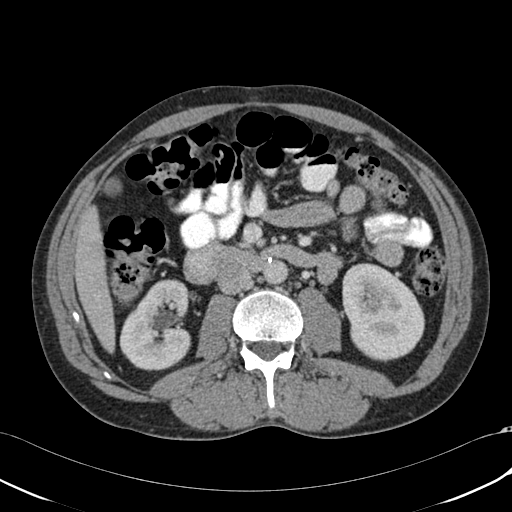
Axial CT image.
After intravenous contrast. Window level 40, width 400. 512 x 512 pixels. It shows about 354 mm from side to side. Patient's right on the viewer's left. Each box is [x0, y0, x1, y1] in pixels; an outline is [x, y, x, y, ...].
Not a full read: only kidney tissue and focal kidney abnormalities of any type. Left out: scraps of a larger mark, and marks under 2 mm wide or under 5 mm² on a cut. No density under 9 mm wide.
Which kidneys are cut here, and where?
The right renal parenchyma is at [118, 278, 192, 371]. Left kidney [341, 262, 426, 362]; the slice crosses its lower third.
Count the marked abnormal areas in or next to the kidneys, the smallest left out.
None to list on this cut.
No focal abnormality is marked in the left kidney on this image.